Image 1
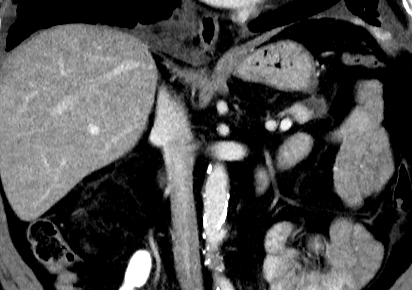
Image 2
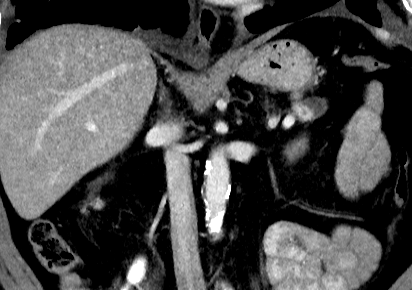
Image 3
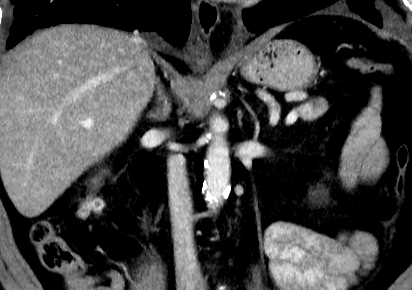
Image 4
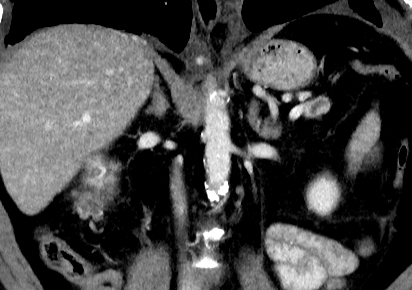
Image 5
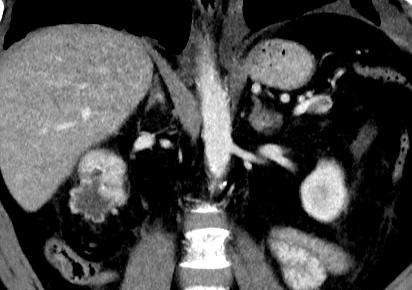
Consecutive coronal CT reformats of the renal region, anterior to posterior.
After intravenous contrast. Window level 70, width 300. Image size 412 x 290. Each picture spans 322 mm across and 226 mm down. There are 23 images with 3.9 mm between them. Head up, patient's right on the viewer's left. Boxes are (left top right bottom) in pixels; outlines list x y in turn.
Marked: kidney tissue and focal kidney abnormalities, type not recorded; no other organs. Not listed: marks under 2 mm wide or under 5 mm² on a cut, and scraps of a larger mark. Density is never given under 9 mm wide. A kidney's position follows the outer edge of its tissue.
Right kidney: first seen on image 3. The left kidney comes into view on image 4. Image 5: right kidney outline (93 152 103 152 110 156 116 156 120 158 124 164 122 182 124 199 120 205 114 211 111 212 107 212 106 209 107 202 104 201 98 193 98 188 100 186 100 171 95 171 89 175 92 180 91 187 86 187 82 191 75 194 76 210 73 210 70 206 72 200 72 190 79 179 79 168 81 161 88 154) and left kidney (298 159 349 225). A focal abnormality on the right continues beyond image 5.
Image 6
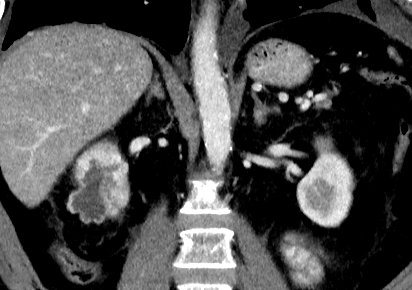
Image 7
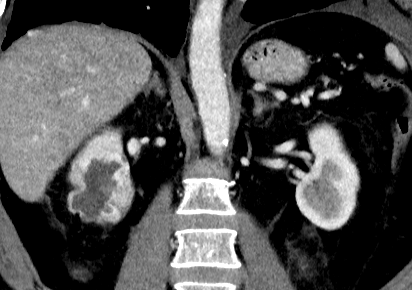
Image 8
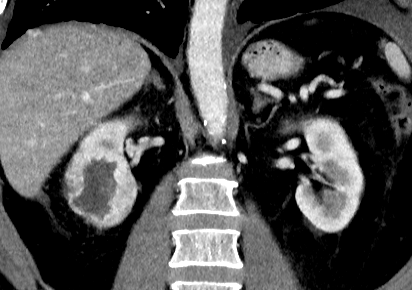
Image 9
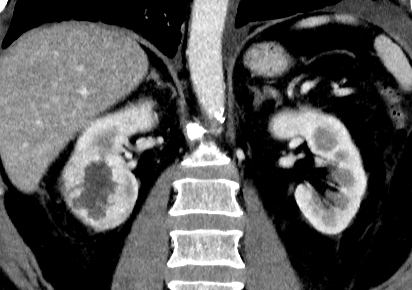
Image 6: right kidney outline (103 142 111 142 116 144 122 159 127 163 128 194 130 196 129 201 119 216 109 216 101 218 108 210 104 205 102 192 105 192 108 188 108 185 113 182 110 180 110 178 105 173 113 170 116 168 102 168 93 161 91 163 91 168 86 173 86 179 83 181 86 184 85 188 73 197 72 211 68 207 68 200 69 196 75 189 76 162 87 150) and left kidney (295 136 356 230). Focal abnormality of the right kidney, anteromedial interpolar region, 6 by 5 mm, on images 6 to 7, widest on image 7 at (121 156 128 163). Another focal abnormality on the right continues beyond image 9.
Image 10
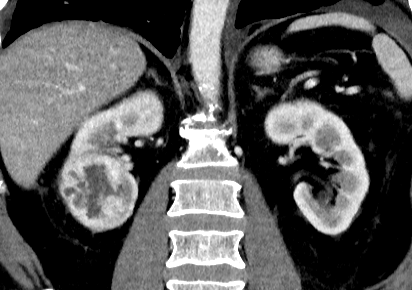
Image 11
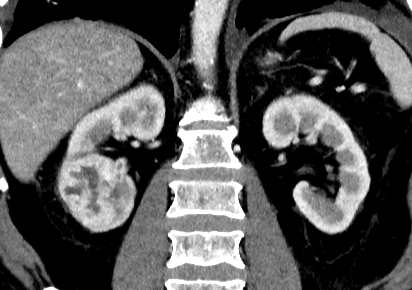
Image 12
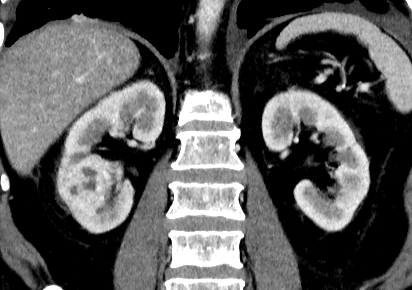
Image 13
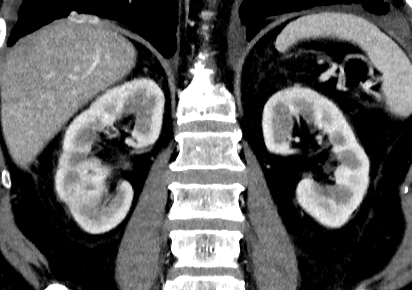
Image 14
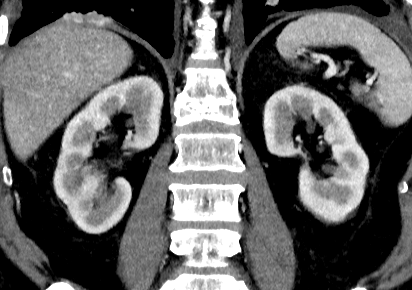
Image 11: right kidney (56 83 167 235) and left kidney (261 93 372 237). 47 by 38 mm focal abnormality of the right kidney, anterior lower pole, on images 3 to 13, widest on image 8 at outline (93 158 96 160 105 159 108 162 115 162 116 166 114 171 114 179 117 185 115 192 110 197 110 212 103 218 87 216 83 214 81 210 74 208 72 205 73 198 79 195 83 189 83 170 86 165 91 162); about 25 HU inside, darker than the nearby kidney tissue (about 140 HU).
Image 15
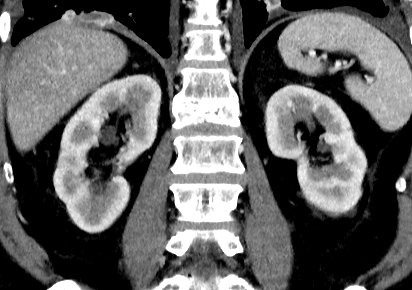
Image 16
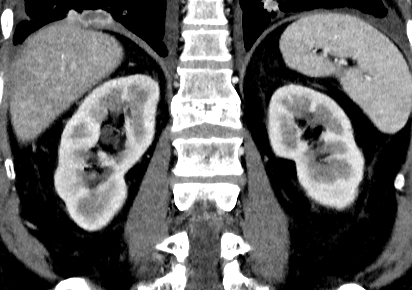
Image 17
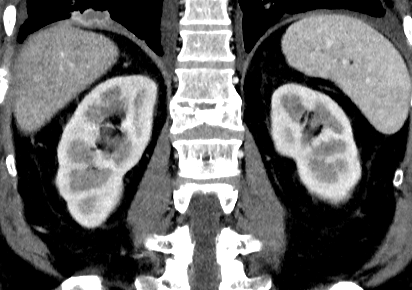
Image 16: right kidney (53 72 161 234) and left kidney (266 82 366 211). 9 by 4 mm focal abnormality of the left kidney, lateral interpolar region, on images 15 to 16, widest on image 15 at (347 126 354 132).
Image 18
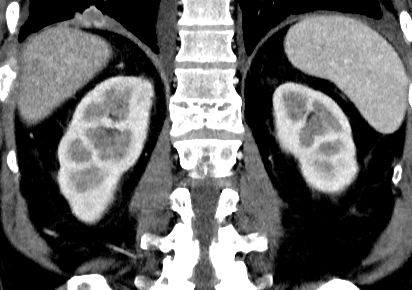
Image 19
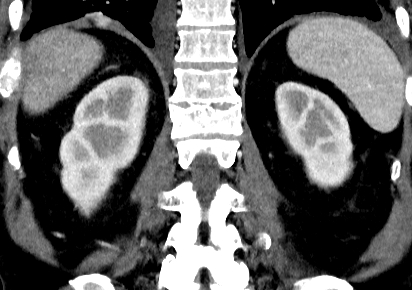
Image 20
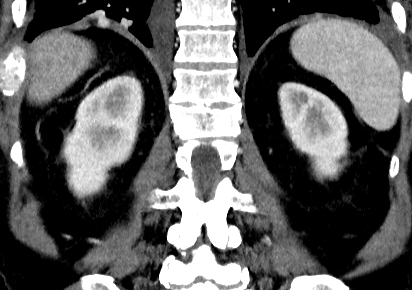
Image 19: right kidney (58 72 150 214) and left kidney (274 79 355 189). Images 18 to 20: no focal abnormality recorded.
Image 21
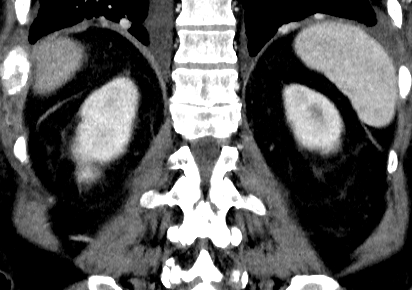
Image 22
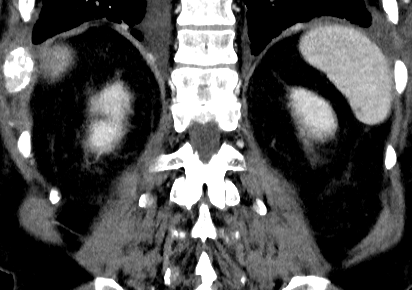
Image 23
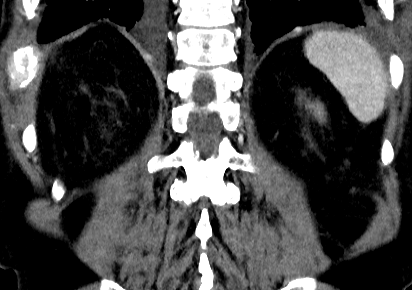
Image 21: right kidney (72 74 141 184) and left kidney (281 82 346 155). Images 21 to 23: no focal abnormality recorded. The right kidney ends on image 22. Left kidney: last seen on image 23.
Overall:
Right kidney: about 13 cm long, about 270 mL of kidney tissue, two marked focal abnormalities.
Left kidney: about 13.5 cm long, about 240 mL of kidney tissue, one marked focal abnormality seen on these images.